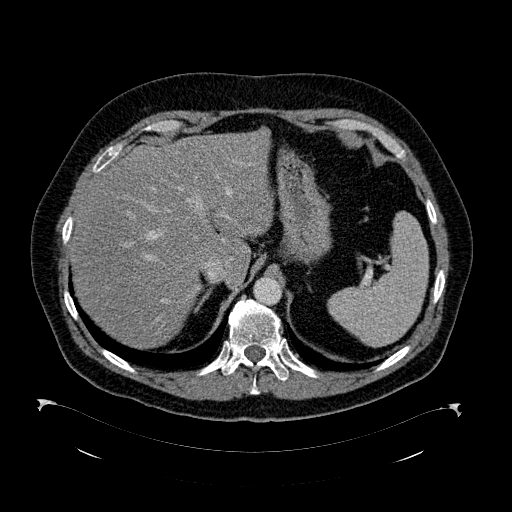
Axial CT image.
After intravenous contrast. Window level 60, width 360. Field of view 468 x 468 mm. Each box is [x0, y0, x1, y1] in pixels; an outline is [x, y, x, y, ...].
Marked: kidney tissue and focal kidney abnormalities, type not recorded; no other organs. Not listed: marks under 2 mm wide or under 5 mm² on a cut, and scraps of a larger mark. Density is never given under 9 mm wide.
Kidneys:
This slice is about 3 cm above the level of the kidneys and shows no kidney.